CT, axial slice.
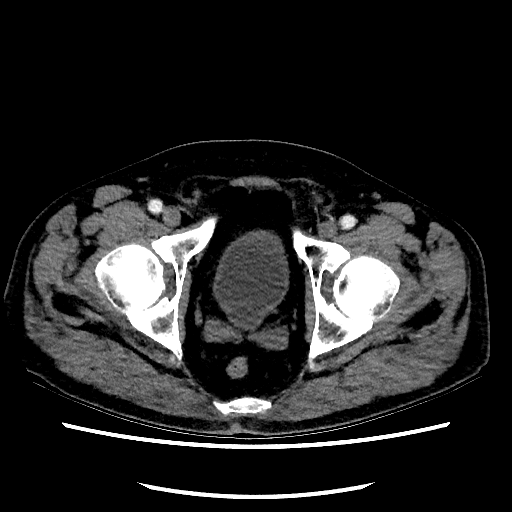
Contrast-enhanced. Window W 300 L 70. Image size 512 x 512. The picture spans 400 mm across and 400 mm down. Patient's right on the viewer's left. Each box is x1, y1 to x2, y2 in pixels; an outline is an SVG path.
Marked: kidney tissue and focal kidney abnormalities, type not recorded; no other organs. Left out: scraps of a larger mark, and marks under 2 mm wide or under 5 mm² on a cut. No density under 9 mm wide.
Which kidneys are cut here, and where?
This slice is about 18 cm below the level of the kidneys and shows no kidney.
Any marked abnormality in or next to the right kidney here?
No.
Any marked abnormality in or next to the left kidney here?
No.